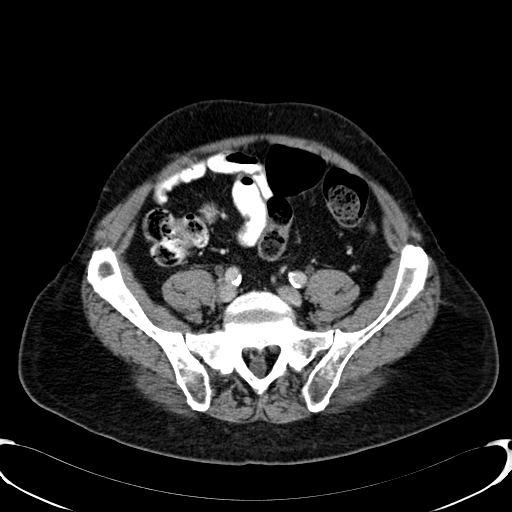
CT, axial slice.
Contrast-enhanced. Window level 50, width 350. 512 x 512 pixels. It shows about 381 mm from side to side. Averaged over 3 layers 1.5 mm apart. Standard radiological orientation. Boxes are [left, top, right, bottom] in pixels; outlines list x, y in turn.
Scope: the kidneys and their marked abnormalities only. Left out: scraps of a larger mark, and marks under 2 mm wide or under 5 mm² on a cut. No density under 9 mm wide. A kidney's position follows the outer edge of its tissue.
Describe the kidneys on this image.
No kidney is on this slice, which lies about 7 cm below the level of the kidneys.